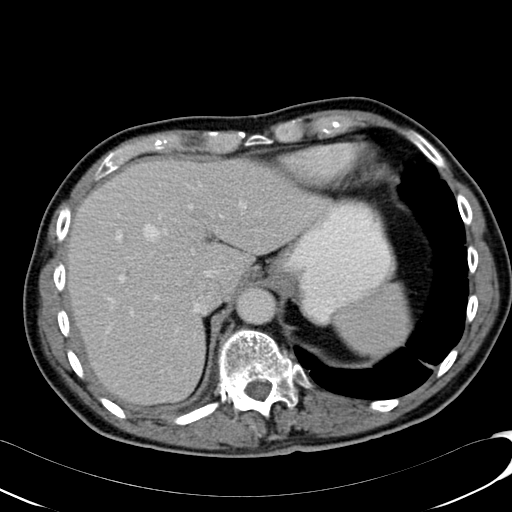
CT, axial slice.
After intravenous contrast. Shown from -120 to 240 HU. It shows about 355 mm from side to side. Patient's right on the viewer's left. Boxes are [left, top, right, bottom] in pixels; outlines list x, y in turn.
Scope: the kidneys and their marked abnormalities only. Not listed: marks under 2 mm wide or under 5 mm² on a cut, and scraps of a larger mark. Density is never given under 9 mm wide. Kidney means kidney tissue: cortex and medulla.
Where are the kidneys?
The slice lies above the level of the kidneys, by less than 3 cm; no kidney tissue is cut.
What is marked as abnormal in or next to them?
None.